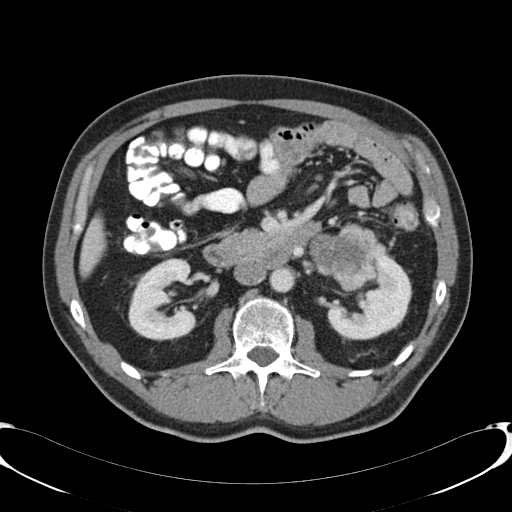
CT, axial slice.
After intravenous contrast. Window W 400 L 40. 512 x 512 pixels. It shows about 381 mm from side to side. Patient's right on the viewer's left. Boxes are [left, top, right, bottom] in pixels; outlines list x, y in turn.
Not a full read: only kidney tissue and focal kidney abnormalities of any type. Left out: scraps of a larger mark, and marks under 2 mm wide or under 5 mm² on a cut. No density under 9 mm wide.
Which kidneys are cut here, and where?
The right renal parenchyma is at [127, 258, 196, 341], cut through its middle third. Left kidney tissue: outline [384, 252, 393, 261, 395, 261, 402, 267, 410, 280, 412, 296, 405, 317, 394, 329, 368, 339, 351, 339, 344, 337, 335, 330, 328, 320, 328, 312, 330, 306, 345, 306, 347, 308, 349, 317, 354, 313, 361, 314, 363, 312, 362, 304, 365, 302, 367, 298, 367, 291, 379, 285, 379, 284, 373, 279, 377, 274, 376, 269], cut through its middle third.
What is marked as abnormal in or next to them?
The left kidney has a focal lesion of 55 x 49 mm, anteromedial part, outline [348, 224, 355, 224, 364, 229, 369, 229, 373, 231, 378, 242, 384, 247, 384, 254, 376, 270, 377, 275, 373, 279, 368, 280, 363, 286, 353, 290, 346, 290, 334, 279, 320, 274, 315, 268, 310, 252, 310, 244, 316, 235, 327, 234, 332, 236, 337, 236]; attenuation near 70 HU, hypodense to the adjacent parenchyma (140 HU).
The right kidney shows no marked focal lesion here.